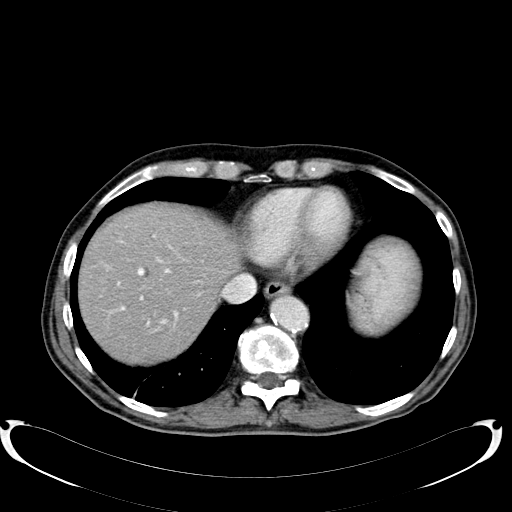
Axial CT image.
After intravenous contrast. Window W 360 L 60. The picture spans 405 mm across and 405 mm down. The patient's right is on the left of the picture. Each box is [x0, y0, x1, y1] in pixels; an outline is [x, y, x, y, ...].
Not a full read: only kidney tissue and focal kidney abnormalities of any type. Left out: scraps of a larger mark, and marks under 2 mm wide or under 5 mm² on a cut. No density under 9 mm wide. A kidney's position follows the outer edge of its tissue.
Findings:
The slice lies above the level of the kidney, by about 7 cm; no kidney tissue is cut.